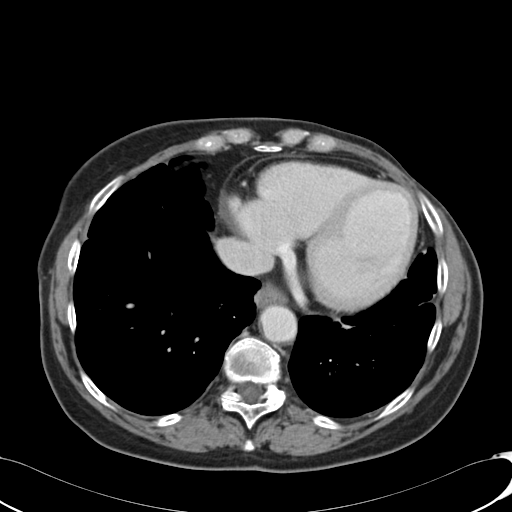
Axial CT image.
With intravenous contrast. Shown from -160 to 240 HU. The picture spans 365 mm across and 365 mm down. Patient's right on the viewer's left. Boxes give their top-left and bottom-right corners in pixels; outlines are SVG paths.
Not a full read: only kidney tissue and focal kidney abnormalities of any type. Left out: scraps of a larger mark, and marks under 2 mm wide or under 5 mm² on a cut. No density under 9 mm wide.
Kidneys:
This slice is roughly 4 cm above the level of the kidneys and shows no kidney.